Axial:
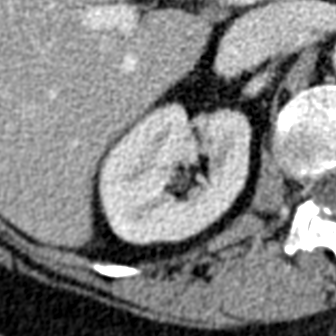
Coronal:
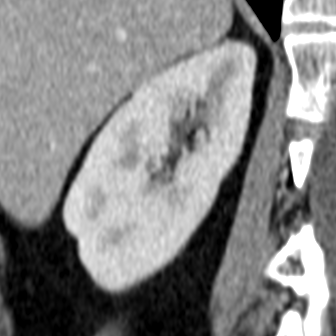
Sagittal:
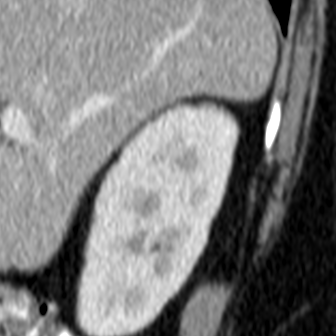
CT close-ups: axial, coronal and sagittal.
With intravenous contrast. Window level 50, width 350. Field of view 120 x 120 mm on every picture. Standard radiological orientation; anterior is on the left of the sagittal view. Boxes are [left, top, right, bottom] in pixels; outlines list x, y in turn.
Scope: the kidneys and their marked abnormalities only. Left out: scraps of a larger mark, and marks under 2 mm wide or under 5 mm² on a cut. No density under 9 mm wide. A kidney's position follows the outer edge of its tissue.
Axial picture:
Right kidney [99, 102, 255, 248].
No focal abnormality is recorded in the right kidney on this cut.
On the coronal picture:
Right kidney [60, 37, 259, 296].
No focal abnormality is marked in the right kidney on this image.
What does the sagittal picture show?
Right kidney [76, 105, 240, 335].
No focal abnormality is marked in the right kidney on this image.